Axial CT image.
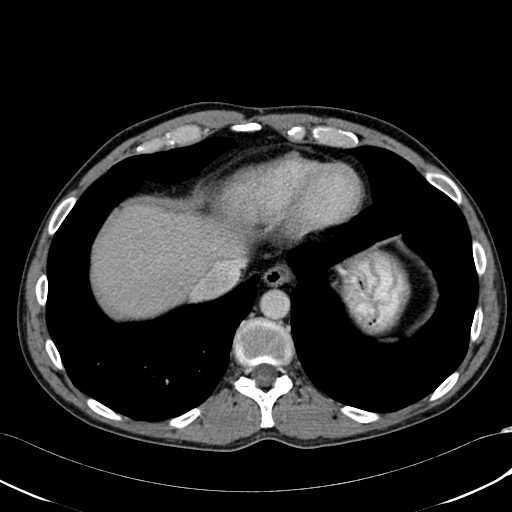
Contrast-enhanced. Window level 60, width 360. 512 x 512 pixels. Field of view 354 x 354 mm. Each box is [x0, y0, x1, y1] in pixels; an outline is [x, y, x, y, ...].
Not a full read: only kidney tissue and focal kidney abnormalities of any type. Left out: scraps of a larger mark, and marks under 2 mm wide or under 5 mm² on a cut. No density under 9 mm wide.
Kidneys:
This slice is about 6 cm above the level of the kidneys and shows no kidney.